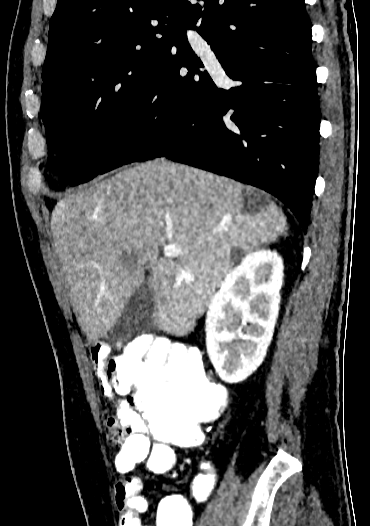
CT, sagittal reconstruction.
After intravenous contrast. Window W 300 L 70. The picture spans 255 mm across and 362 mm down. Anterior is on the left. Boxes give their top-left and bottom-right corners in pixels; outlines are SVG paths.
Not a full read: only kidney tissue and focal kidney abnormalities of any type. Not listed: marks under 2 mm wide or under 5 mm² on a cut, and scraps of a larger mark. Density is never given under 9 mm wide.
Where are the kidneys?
Right kidney tissue: outline M261 250H267L269 252L276 253L283 260V283L281 288V304L276 320L275 330L271 338L270 347L268 348L261 365L244 382L237 384H228L220 379L215 369V366L212 363L209 350L207 348L206 319L207 313L209 311V304L213 296L220 288V285L228 273L234 267L239 265L249 254L259 252Z.
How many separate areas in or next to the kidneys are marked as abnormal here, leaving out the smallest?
None.
No focal abnormality is marked in the right kidney on this image.